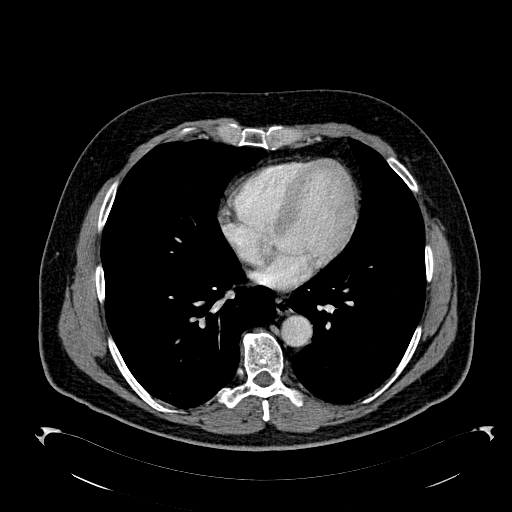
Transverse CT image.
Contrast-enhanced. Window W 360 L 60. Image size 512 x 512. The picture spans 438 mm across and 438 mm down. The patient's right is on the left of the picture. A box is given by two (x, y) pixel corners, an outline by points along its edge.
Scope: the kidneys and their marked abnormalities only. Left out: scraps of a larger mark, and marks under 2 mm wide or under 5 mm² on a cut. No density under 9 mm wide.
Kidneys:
The slice lies above the level of the kidneys, by about 11 cm; no kidney tissue is cut.